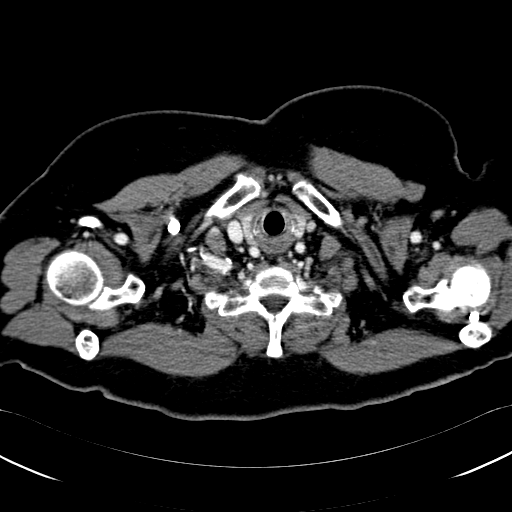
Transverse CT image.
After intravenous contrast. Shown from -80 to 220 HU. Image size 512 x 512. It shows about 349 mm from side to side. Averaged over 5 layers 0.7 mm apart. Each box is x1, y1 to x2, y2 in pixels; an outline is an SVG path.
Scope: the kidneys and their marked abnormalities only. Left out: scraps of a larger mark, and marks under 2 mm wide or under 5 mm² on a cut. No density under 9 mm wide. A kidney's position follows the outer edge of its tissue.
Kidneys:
The slice lies above the level of the kidneys, by roughly 22 cm; no kidney tissue is cut.